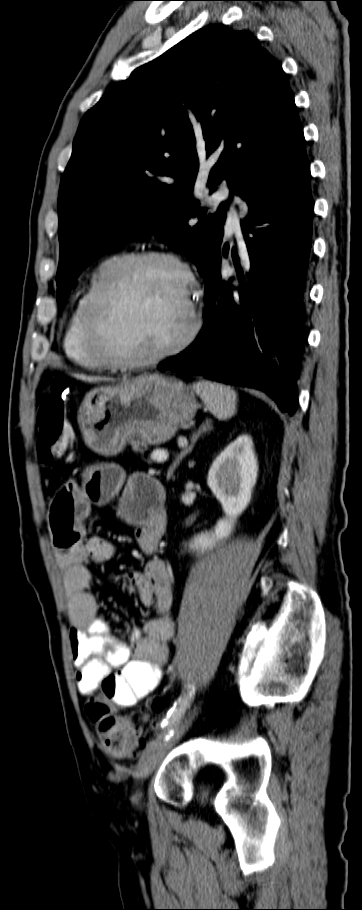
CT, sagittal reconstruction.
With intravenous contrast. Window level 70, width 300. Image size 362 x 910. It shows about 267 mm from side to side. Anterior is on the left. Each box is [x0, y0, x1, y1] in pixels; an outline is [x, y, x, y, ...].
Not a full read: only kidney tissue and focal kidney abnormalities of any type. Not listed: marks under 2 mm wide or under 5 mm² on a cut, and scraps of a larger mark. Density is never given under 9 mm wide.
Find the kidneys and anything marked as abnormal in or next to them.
Left kidney [186, 431, 260, 555].
The left kidney shows no marked lesion here.